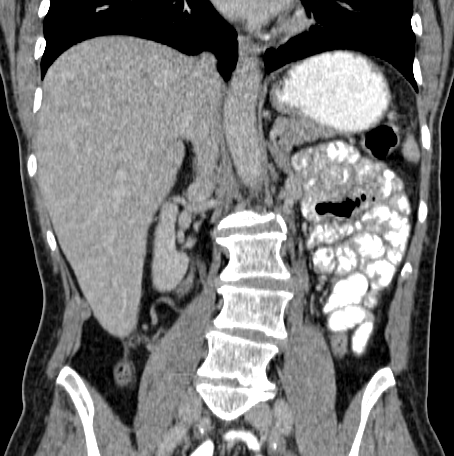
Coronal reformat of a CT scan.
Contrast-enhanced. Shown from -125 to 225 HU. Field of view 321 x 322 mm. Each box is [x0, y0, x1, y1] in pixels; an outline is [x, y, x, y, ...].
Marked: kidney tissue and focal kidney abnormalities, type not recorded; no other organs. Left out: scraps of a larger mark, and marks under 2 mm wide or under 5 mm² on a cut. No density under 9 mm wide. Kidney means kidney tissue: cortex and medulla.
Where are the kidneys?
The right renal parenchyma is at [149, 204, 190, 293]. No left kidney on this image.
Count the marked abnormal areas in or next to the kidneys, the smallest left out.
None.
The right kidney shows no marked focal lesion here.